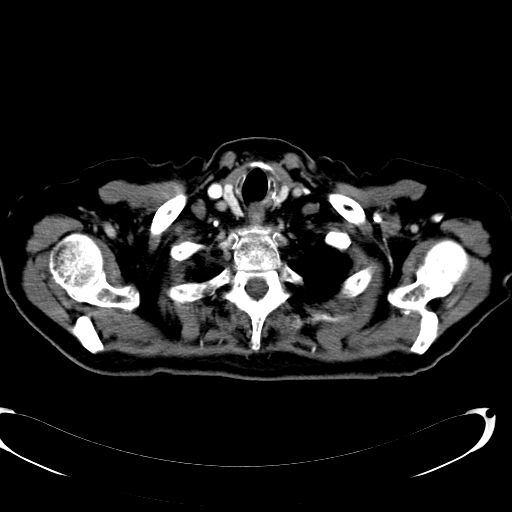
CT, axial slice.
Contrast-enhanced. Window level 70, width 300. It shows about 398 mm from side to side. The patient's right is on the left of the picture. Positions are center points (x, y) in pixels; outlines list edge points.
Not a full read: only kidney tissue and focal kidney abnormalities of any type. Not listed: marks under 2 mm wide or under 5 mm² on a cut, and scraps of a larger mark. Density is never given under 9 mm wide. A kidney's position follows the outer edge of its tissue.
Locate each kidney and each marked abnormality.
No kidney is on this slice, which lies roughly 25 cm above the level of the kidneys.